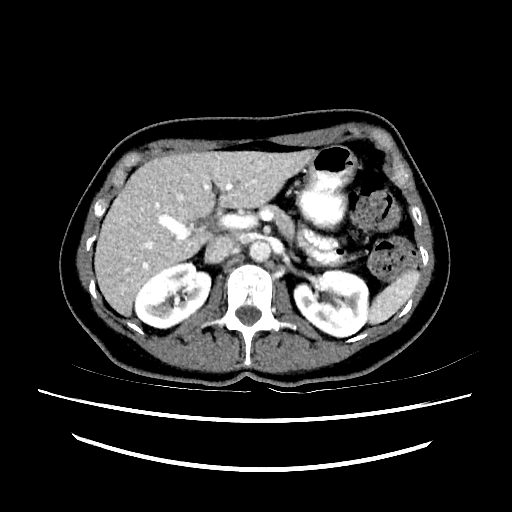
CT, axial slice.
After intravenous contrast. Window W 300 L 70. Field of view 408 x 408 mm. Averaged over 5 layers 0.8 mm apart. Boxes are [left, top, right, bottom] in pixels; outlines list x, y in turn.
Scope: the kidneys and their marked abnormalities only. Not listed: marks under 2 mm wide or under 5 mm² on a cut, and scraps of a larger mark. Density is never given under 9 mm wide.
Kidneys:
Right kidney tissue: [134, 262, 214, 331]. Left kidney [292, 269, 371, 340], cut through its middle third.
No abnormality is recorded in either kidney on this cut.